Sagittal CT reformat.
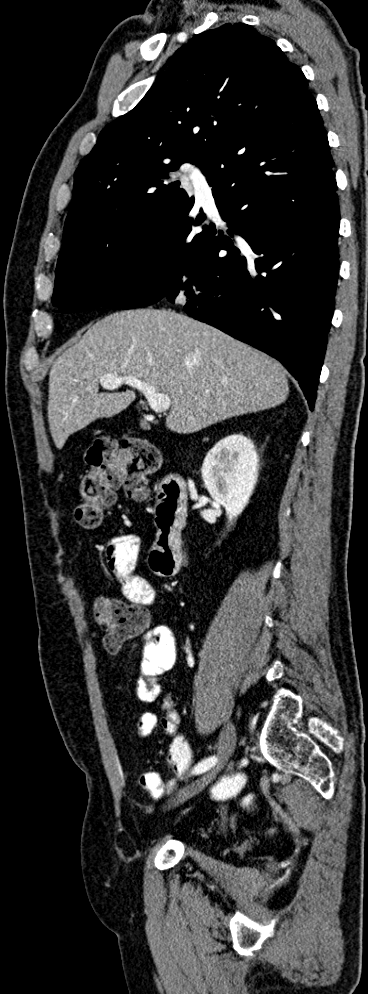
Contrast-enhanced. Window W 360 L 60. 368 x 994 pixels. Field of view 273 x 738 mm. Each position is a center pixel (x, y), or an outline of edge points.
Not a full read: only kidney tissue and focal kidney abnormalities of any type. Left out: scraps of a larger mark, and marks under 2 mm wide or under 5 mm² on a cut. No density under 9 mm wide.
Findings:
Right kidney tissue: outline (234, 433) (243, 434) (253, 442) (254, 446) (258, 451) (259, 470) (257, 483) (247, 504) (237, 516) (230, 517) (224, 506) (217, 501) (214, 501) (205, 487) (203, 481) (203, 463) (209, 451) (218, 441).
The right kidney shows no marked focal lesion here.